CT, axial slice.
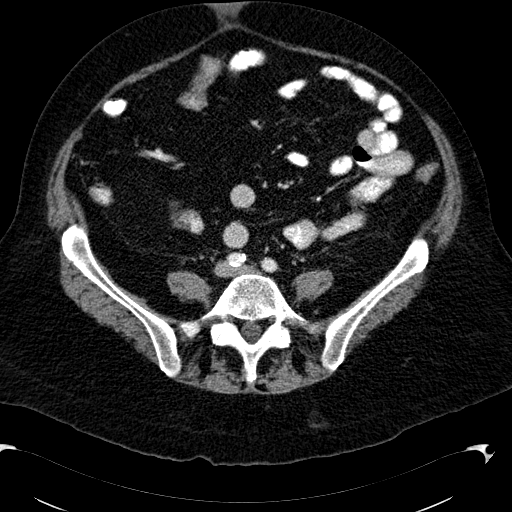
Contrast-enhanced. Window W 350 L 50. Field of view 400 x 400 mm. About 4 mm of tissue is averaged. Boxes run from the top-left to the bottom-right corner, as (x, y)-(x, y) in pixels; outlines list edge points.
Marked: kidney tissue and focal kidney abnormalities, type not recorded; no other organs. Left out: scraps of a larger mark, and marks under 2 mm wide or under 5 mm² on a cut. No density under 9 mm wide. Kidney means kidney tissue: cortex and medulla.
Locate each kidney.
No kidney is on this slice, which lies about 4 cm below the level of the kidneys.
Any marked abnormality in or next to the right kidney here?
No.
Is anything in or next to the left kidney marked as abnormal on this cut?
No.